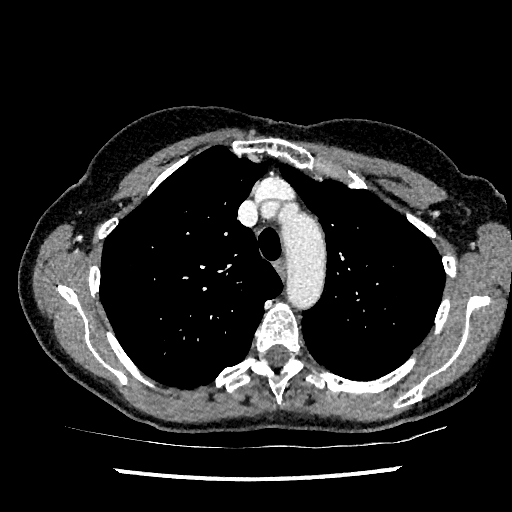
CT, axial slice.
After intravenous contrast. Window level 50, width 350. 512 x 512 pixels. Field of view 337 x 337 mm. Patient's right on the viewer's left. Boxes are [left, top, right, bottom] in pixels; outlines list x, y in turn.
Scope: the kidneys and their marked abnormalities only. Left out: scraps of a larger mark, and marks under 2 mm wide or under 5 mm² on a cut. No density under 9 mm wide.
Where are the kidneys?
The slice lies above the level of the kidneys, by about 21 cm; no kidney tissue is cut.
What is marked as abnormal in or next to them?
None.